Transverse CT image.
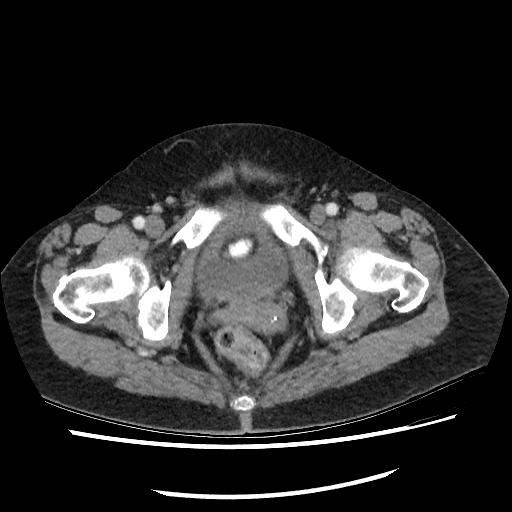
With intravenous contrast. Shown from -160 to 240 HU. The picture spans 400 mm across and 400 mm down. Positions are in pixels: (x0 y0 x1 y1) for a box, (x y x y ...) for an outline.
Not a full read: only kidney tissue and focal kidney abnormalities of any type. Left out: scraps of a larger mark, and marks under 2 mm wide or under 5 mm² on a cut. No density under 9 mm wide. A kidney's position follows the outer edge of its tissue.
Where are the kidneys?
No kidney is on this slice, which lies about 15 cm below the level of the kidneys.
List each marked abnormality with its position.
None.